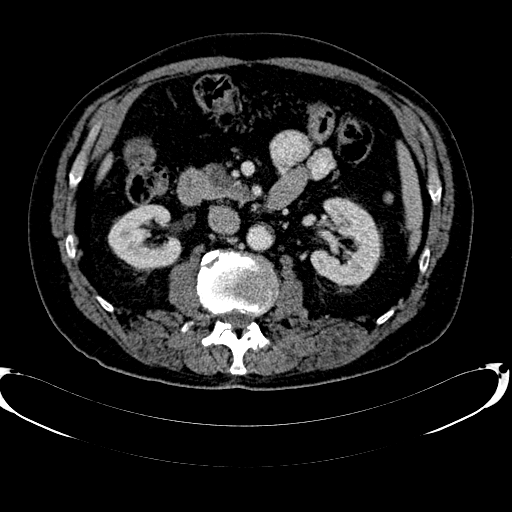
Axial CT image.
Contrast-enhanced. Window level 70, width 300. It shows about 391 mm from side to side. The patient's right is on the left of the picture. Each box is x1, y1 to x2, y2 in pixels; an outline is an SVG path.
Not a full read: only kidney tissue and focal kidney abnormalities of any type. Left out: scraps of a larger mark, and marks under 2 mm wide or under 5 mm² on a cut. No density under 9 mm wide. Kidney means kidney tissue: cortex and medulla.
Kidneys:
The right renal parenchyma is at x1=106 y1=202 x2=182 y2=272. The left renal parenchyma is at x1=308 y1=196 x2=382 y2=287; the slice crosses its interpolar region.
No focal lesion is recorded in either kidney on this cut.